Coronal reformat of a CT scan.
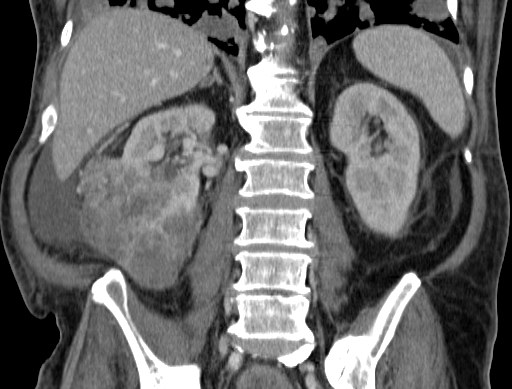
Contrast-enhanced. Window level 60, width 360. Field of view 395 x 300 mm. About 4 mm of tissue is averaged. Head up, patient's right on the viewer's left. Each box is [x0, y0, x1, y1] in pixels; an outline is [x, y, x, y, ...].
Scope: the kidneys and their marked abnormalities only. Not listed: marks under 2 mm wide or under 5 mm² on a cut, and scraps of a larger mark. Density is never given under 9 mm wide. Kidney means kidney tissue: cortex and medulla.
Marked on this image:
Right kidney tissue: in two parts, outline [194, 104, 204, 105, 210, 109, 214, 115, 214, 124, 210, 132, 205, 137, 201, 137, 197, 131, 191, 126, 186, 130, 171, 131, 165, 137, 165, 149, 162, 157, 151, 166, 149, 171, 146, 171, 144, 168, 141, 169, 138, 166, 135, 166, 120, 159, 126, 145, 126, 142, 130, 137, 132, 131, 137, 123, 144, 117, 152, 113, 155, 113, 161, 109, 167, 109, 172, 106, 184, 107, 187, 105] and outline [193, 162, 197, 162, 199, 164, 197, 169, 199, 179, 199, 199, 194, 202, 193, 208, 186, 208, 183, 204, 176, 200, 180, 195, 177, 192, 169, 189, 152, 188, 155, 181, 159, 180, 161, 178, 151, 176, 150, 173, 174, 175, 180, 169, 190, 165]. Left kidney tissue: [328, 80, 422, 238].
[{"finding": "abnormality", "kidney": "right", "size": "118 by 91 mm", "density": "attenuation near 55 HU, darker than the nearby kidney tissue (about 85 HU)", "location": "outline [93, 157, 124, 159, 150, 172, 152, 176, 161, 177, 160, 180, 156, 181, 151, 187, 154, 189, 170, 189, 178, 192, 180, 196, 175, 199, 184, 204, 187, 208, 192, 208, 194, 201, 198, 201, 199, 205, 202, 207, 202, 218, 196, 233, 197, 240, 193, 246, 186, 251, 190, 253, 190, 258, 184, 261, 182, 264, 183, 268, 178, 272, 176, 276, 177, 279, 175, 281, 178, 284, 175, 284, 171, 288, 150, 288, 140, 285, 135, 280, 129, 278, 130, 274, 127, 271, 115, 264, 115, 259, 104, 255, 100, 255, 98, 254, 95, 248, 85, 247, 83, 245, 82, 242, 84, 239, 84, 236, 80, 228, 84, 224, 80, 208, 81, 205, 84, 203, 78, 196, 81, 190, 79, 185, 81, 176, 78, 174, 79, 171, 82, 171, 85, 168, 87, 160]"}]
No abnormality is recorded in the left kidney on this cut.